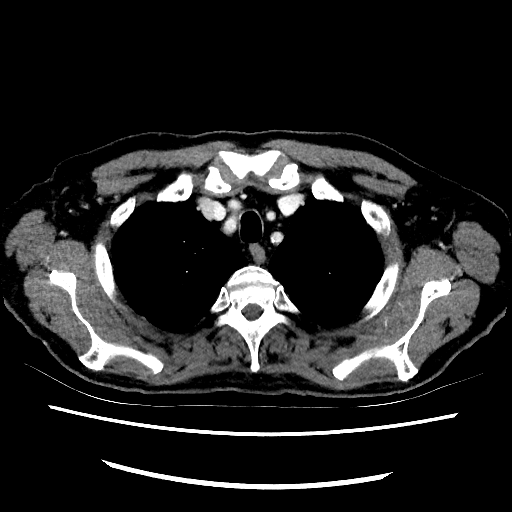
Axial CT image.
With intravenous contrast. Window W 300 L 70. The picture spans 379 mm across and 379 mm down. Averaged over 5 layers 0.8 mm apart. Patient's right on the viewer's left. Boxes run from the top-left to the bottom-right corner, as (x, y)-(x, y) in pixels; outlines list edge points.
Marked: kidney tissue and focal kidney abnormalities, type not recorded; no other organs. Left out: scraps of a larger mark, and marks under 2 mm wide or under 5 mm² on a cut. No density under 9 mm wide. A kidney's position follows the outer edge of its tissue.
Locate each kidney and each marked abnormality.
No kidney is on this slice, which lies roughly 25 cm above the level of the kidneys.